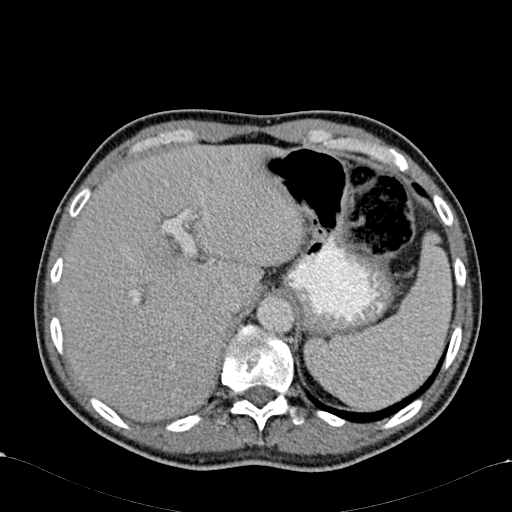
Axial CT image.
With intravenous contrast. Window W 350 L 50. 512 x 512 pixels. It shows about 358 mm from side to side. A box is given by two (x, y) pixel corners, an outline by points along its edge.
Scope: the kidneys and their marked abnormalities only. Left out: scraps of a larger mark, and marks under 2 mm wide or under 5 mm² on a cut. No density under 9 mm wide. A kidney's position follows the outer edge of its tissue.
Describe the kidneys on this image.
No kidney is on this slice, which lies less than 3 cm above the level of the kidney.